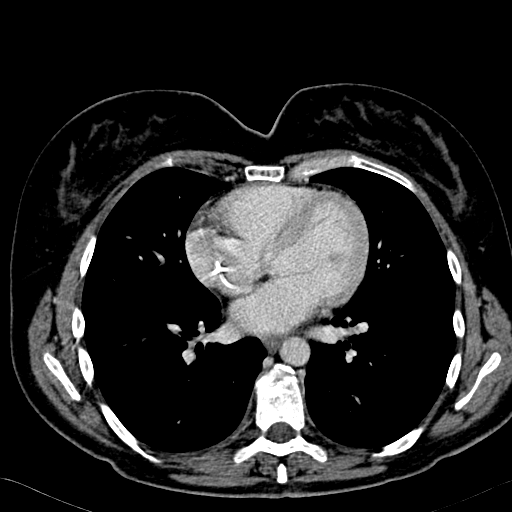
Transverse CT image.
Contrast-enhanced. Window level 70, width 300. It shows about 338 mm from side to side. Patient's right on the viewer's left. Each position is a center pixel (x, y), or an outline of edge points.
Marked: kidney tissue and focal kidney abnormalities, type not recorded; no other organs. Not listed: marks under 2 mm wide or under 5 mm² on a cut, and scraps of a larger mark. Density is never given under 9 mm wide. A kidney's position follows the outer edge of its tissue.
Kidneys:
The slice lies above the level of the kidneys, by about 9 cm; no kidney tissue is cut.